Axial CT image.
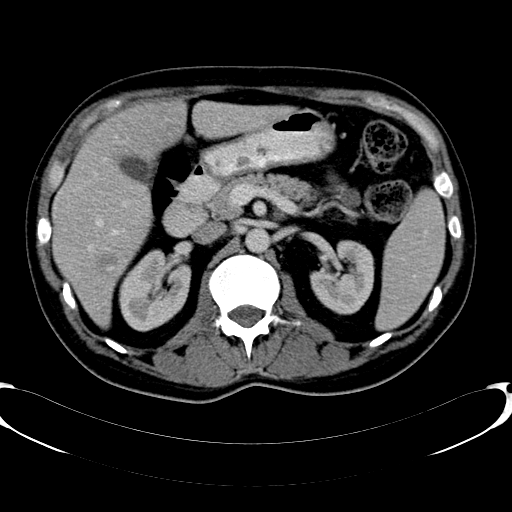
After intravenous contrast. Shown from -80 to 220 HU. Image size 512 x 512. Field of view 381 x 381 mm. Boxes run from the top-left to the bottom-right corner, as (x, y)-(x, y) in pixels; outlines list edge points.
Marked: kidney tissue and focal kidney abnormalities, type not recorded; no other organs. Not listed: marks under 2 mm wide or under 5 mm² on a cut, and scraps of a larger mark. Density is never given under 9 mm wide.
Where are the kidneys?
Right kidney (119, 248)-(193, 334). The left renal parenchyma is at (308, 238)-(376, 316); the slice crosses its middle third.
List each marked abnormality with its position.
No focal lesion is recorded in either kidney on this cut.